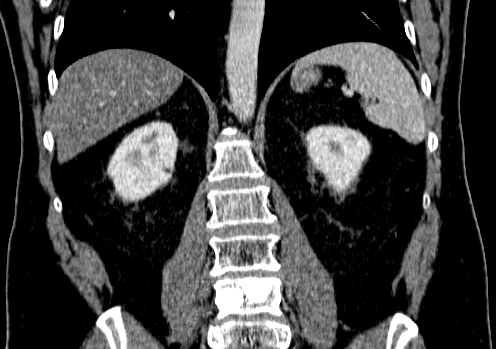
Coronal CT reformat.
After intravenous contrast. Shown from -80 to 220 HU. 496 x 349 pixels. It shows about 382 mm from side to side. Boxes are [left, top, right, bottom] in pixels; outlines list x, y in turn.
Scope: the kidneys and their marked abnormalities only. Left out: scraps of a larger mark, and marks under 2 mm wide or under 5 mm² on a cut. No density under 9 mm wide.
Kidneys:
The right renal parenchyma is at [105, 119, 180, 205]. Left kidney [302, 123, 372, 191].
[{"finding": "abnormality", "kidney": "right", "notes": "only its edge is cut here", "location": "[163, 167, 172, 174]"}]
No focal abnormality is marked in the left kidney on this image.